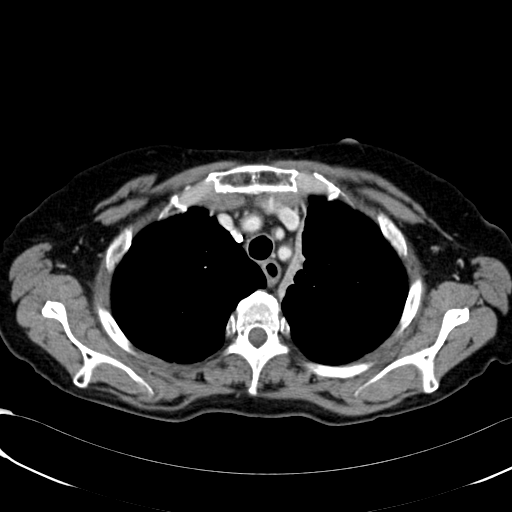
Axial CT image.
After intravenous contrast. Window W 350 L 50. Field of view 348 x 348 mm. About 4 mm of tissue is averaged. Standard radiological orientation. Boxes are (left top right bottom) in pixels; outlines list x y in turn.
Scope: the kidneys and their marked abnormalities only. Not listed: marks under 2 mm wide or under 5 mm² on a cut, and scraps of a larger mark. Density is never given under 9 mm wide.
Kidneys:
No kidney is on this slice, which lies roughly 22 cm above the level of the kidneys.